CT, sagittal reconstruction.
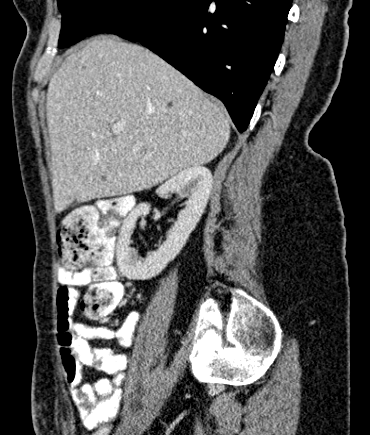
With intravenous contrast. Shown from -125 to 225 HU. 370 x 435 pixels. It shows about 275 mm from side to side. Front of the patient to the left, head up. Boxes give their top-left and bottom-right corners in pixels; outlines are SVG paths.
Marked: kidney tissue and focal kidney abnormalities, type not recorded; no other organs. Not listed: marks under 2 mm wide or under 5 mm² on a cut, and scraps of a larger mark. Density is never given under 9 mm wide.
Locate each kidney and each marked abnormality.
Right kidney x1=114 y1=164 x2=214 y2=282.
The right kidney shows no marked abnormality here.